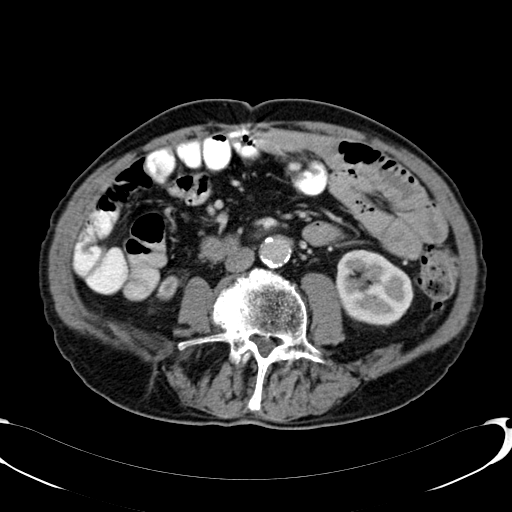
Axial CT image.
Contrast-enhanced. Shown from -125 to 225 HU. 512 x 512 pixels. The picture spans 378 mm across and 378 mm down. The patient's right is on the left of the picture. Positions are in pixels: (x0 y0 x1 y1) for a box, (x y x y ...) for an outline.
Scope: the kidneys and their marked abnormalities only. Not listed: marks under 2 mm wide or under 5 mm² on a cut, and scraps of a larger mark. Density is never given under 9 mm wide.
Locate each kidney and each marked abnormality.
The right renal parenchyma is at (156 274 181 301), at the level of its lower pole. Left kidney (334 248 415 327); the slice crosses its lower pole.
No focal abnormality is marked in either kidney on this image.